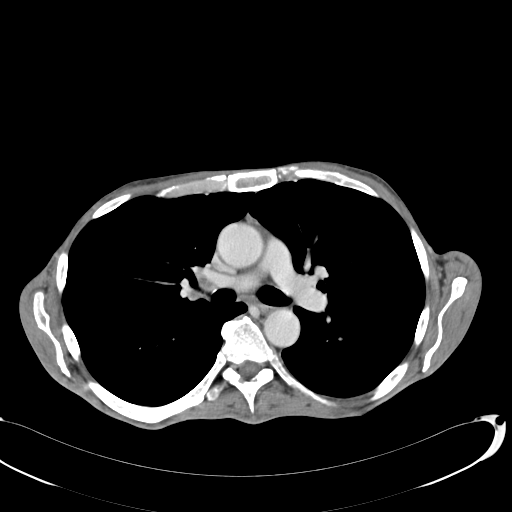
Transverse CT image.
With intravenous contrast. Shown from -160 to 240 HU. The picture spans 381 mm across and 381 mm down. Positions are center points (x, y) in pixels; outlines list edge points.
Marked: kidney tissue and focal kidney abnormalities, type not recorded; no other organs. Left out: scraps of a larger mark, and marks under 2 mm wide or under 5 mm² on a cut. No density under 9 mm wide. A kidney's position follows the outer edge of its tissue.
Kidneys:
This slice is roughly 21 cm above the level of the kidney and shows no kidney.